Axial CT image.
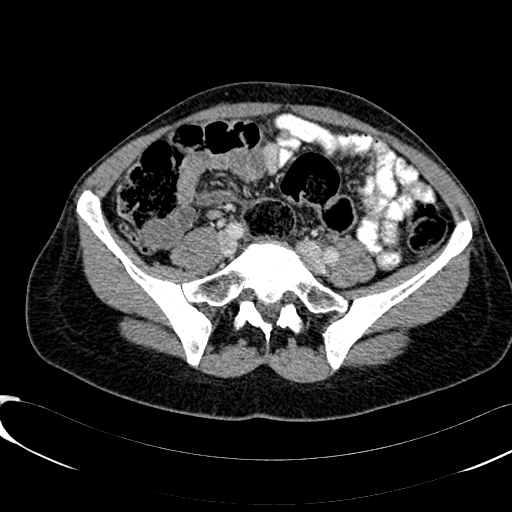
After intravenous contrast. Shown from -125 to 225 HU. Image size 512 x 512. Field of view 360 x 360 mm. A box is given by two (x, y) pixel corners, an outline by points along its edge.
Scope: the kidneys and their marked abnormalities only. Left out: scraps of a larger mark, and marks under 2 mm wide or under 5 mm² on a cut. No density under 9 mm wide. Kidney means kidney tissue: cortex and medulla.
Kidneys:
No kidney is on this slice, which lies roughly 5 cm below the level of the kidneys.